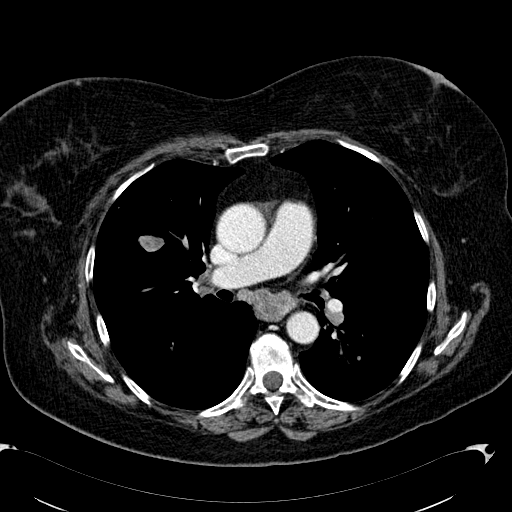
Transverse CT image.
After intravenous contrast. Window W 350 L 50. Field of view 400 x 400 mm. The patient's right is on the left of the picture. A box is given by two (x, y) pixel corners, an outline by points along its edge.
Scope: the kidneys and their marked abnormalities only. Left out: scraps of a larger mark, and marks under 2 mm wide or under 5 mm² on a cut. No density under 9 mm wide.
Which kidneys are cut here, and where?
No kidney is on this slice, which lies about 12 cm above the level of the kidneys.
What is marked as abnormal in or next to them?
None.